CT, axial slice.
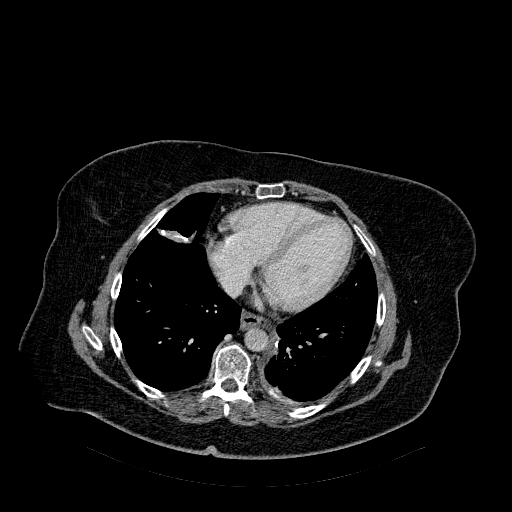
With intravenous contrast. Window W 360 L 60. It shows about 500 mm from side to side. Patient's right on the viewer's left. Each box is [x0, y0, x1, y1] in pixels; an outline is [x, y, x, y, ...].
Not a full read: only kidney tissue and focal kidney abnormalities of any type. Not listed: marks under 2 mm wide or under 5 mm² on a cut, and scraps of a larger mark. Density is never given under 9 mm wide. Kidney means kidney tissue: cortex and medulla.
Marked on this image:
This slice is about 9 cm above the level of the kidneys and shows no kidney.